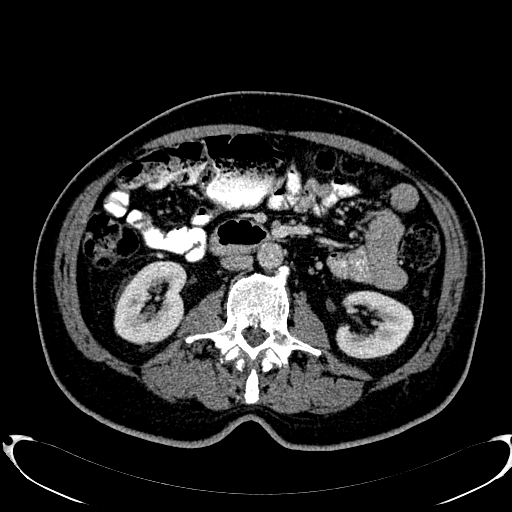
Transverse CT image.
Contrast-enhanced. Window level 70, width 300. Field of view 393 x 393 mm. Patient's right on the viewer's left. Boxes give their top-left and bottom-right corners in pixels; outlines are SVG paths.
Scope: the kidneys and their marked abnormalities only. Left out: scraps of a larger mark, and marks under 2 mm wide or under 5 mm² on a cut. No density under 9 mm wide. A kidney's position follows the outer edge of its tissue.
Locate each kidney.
Right kidney x1=113 y1=259 x2=188 y2=346. Left kidney x1=334 y1=289 x2=415 y2=360; the slice crosses its mid portion.
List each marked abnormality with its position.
No focal abnormality is marked in either kidney on this image.